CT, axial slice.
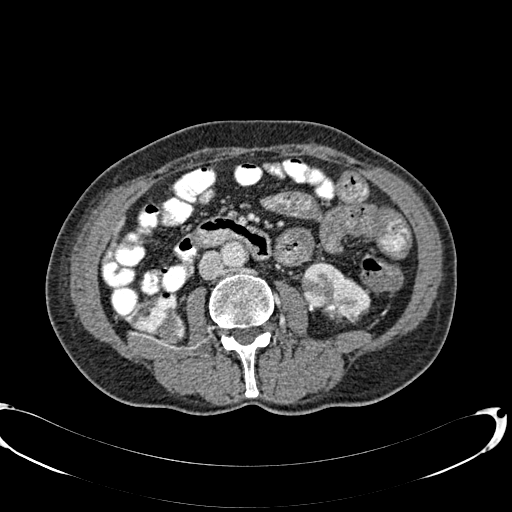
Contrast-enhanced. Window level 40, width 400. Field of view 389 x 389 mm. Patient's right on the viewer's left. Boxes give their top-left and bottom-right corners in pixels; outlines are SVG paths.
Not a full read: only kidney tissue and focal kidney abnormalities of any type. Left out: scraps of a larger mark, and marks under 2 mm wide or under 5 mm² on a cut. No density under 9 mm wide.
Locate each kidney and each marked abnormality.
The right kidney is not seen on this cut. Left kidney tissue: outline M316 263H325L334 267L340 271L345 277L358 284L368 294L370 297V306L361 317L355 320H337L331 315L327 314L322 309L314 308L309 305L308 301L305 299L303 295V291H317L322 287L309 278L302 277L310 266Z, cut through its lower pole.
The left kidney has a focal abnormality of 16 by 11 mm, medial part, at x1=301 y1=277 x2=323 y2=292; mean about 55 HU, lower than the kidney tissue beside it (about 105 HU).